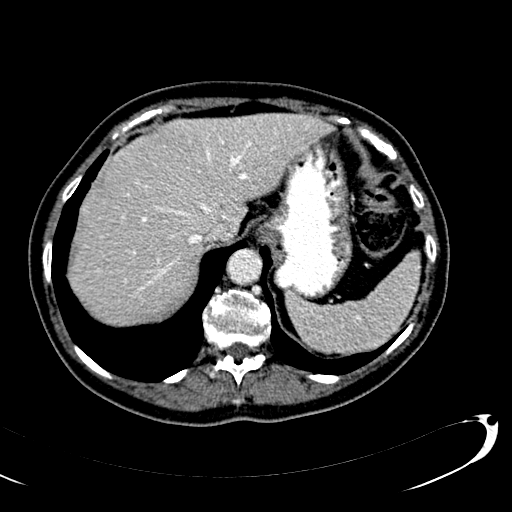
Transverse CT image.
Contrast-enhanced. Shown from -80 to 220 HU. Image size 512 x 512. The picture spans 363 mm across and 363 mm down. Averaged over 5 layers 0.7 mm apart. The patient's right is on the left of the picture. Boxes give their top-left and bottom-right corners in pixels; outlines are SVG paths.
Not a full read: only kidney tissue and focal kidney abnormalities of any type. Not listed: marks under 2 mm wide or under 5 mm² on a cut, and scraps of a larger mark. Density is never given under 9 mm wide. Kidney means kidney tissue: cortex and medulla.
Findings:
This slice is less than 3 cm above the level of the kidneys and shows no kidney.